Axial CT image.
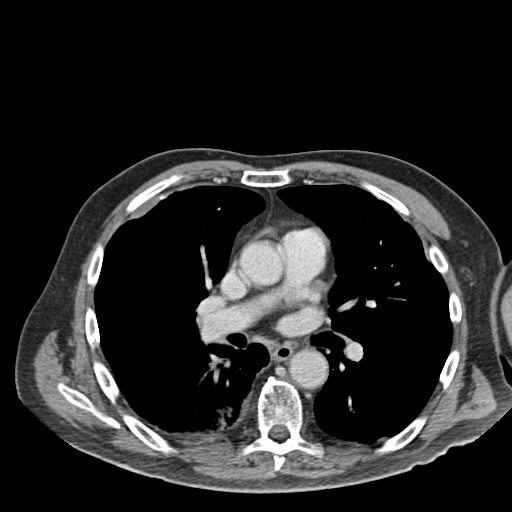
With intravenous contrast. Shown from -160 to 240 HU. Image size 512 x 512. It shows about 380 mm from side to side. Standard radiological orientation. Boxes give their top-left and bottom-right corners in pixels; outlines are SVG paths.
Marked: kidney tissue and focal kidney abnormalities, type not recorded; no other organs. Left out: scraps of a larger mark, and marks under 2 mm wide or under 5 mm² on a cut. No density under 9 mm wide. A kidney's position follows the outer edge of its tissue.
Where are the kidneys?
The slice lies above the level of the kidney, by roughly 14 cm; no kidney tissue is cut.
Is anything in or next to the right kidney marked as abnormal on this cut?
No.
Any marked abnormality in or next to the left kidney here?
No.